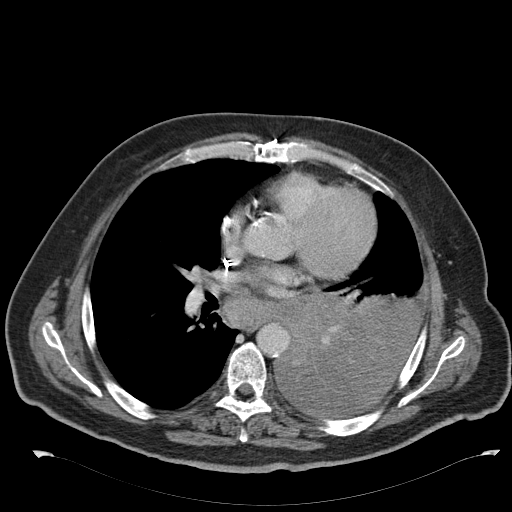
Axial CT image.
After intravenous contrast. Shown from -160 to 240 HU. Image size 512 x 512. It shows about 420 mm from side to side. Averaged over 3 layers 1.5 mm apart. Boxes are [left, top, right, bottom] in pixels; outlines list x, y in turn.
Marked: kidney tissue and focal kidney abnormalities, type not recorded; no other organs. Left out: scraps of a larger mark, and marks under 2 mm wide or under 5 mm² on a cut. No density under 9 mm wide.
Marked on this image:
No kidney is on this slice, which lies roughly 15 cm above the level of the kidneys.